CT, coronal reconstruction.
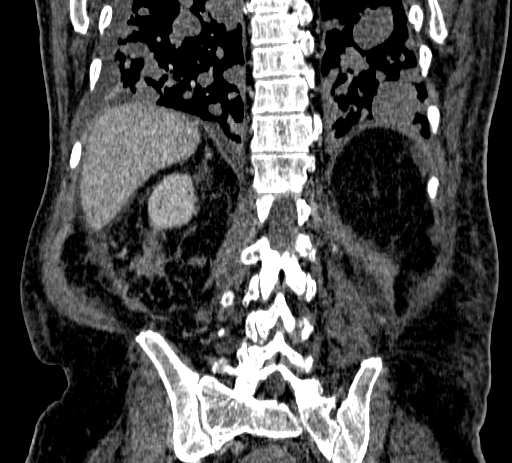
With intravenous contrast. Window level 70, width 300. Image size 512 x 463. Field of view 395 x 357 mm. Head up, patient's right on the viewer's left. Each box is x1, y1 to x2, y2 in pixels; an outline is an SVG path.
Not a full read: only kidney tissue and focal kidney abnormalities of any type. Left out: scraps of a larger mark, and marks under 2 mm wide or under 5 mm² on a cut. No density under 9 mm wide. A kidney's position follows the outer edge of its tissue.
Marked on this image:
Right kidney tissue: outline M167 175H188L192 179L195 212L190 220L182 227L156 229L153 227L149 218V198L152 195L158 183Z. No left kidney on this image.
- The right kidney has a focal lesion of 21 x 10 mm, at x1=119 y1=296 x2=147 y2=314; mean about 40 HU.
- 30 x 19 mm focal lesion of the right kidney, at x1=128 y1=250 x2=170 y2=277; mean about 40 HU.